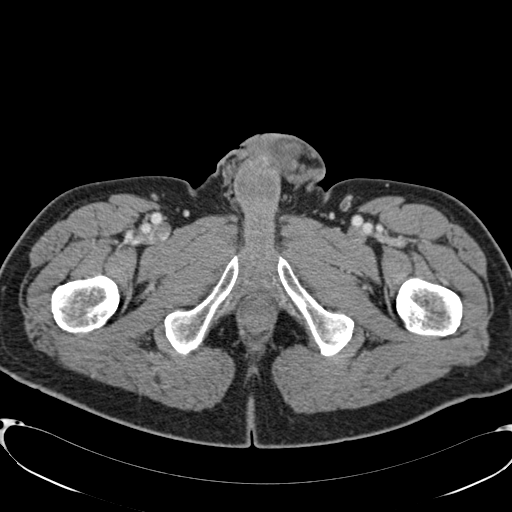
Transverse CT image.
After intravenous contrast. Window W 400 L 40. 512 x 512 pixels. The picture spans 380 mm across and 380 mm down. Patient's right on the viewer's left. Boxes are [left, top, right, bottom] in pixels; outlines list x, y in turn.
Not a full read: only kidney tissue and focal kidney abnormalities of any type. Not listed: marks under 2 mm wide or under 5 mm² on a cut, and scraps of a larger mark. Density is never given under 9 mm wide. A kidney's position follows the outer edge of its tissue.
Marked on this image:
No kidney is on this slice, which lies about 23 cm below the level of the kidney.